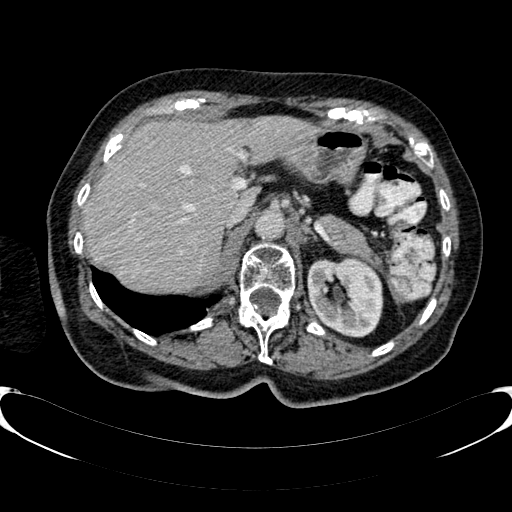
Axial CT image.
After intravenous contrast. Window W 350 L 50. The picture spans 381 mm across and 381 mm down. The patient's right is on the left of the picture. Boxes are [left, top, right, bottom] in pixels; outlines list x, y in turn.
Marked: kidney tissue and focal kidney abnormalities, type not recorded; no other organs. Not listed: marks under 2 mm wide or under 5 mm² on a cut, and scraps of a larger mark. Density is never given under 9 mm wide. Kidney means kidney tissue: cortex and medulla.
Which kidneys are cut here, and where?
The right kidney is not seen on this cut. Left kidney [305, 257, 384, 339].
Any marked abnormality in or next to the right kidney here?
No.
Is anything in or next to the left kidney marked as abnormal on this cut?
No. No focal lesion is recorded in the left kidney on this cut.